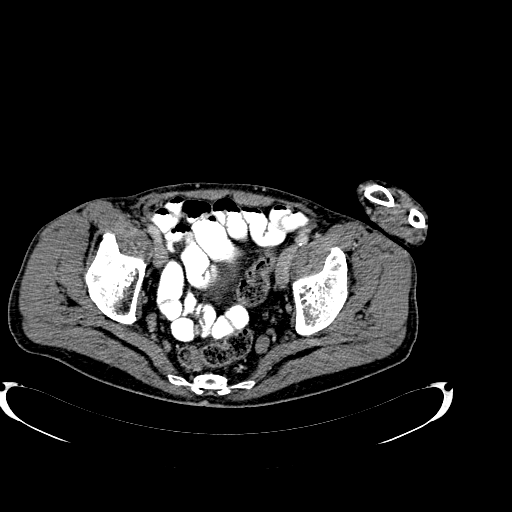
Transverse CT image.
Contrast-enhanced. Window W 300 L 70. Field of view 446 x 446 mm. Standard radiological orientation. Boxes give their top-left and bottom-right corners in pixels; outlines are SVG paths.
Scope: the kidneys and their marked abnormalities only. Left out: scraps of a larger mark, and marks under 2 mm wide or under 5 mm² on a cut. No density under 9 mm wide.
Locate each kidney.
No kidney is on this slice, which lies roughly 13 cm below the level of the kidneys.
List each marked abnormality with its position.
None.